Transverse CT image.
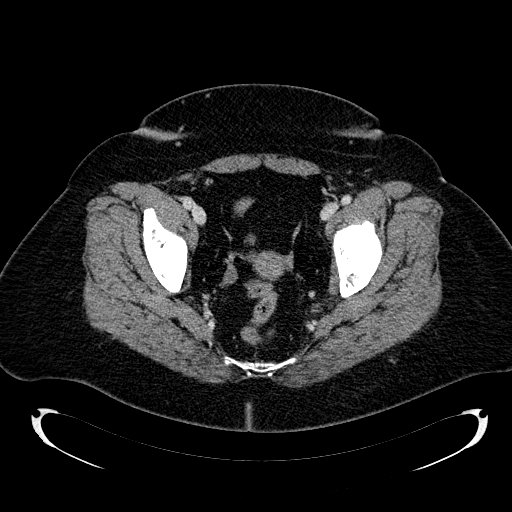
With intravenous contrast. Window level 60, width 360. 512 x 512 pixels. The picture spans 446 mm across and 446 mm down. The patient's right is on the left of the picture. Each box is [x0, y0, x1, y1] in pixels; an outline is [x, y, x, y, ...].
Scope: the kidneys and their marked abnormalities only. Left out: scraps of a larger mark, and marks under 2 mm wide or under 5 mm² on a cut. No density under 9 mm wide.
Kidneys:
The slice lies below the level of the kidneys, by roughly 12 cm; no kidney tissue is cut.